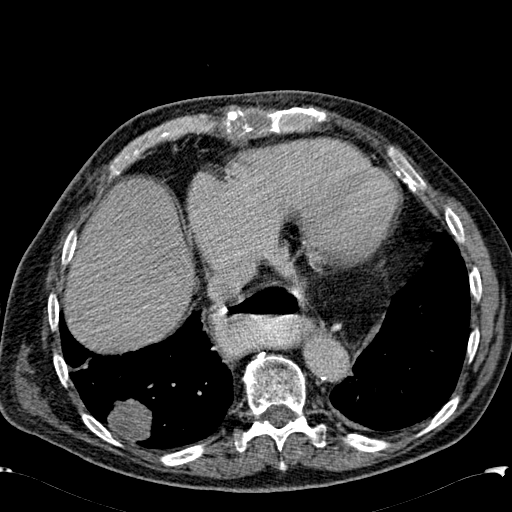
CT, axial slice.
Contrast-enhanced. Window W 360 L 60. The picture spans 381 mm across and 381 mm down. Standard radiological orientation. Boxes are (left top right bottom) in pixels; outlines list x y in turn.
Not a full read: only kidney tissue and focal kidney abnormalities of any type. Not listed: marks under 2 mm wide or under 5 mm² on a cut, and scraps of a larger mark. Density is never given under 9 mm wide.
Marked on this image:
No kidney is on this slice, which lies roughly 6 cm above the level of the kidneys.